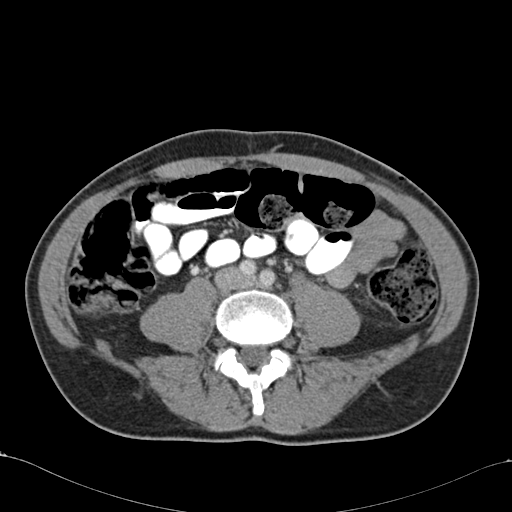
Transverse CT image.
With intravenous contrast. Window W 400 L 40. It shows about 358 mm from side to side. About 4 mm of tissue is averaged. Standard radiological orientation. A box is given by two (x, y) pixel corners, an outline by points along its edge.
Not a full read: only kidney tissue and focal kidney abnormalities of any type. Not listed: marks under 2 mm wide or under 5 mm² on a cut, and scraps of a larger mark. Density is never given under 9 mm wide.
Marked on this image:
This slice is less than 3 cm below the level of the kidney and shows no kidney.